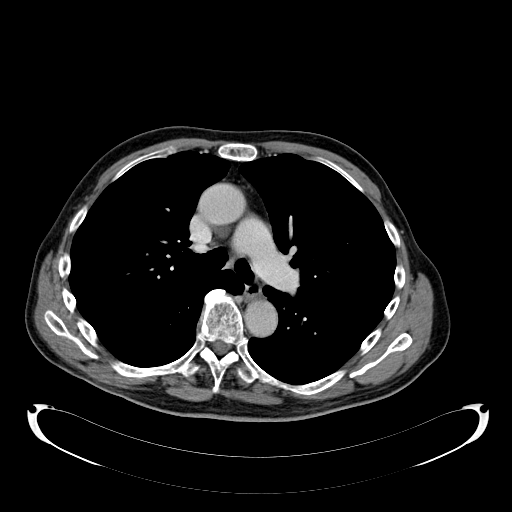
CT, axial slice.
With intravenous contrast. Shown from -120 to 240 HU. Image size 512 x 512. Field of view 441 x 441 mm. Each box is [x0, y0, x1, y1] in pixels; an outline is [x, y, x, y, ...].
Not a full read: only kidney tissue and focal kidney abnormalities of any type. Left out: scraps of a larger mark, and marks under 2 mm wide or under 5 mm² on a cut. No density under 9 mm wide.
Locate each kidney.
This slice is roughly 15 cm above the level of the kidneys and shows no kidney.
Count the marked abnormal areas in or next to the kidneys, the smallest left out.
None.